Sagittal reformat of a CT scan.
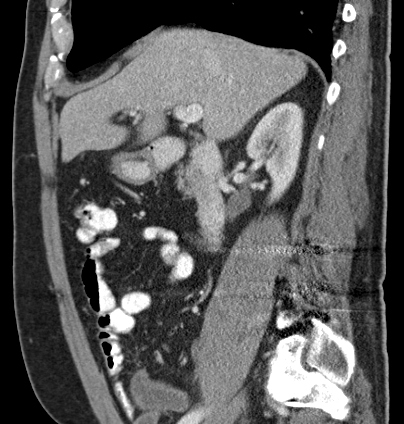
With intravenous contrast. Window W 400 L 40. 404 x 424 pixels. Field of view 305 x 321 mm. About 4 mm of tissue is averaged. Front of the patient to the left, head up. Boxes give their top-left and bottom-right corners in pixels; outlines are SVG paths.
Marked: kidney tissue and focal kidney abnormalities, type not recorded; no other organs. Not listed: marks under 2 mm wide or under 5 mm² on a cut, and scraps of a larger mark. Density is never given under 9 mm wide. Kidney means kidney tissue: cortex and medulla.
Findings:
The right renal parenchyma is at x1=244 y1=101 x2=305 y2=204.
The right kidney shows no marked focal lesion here.